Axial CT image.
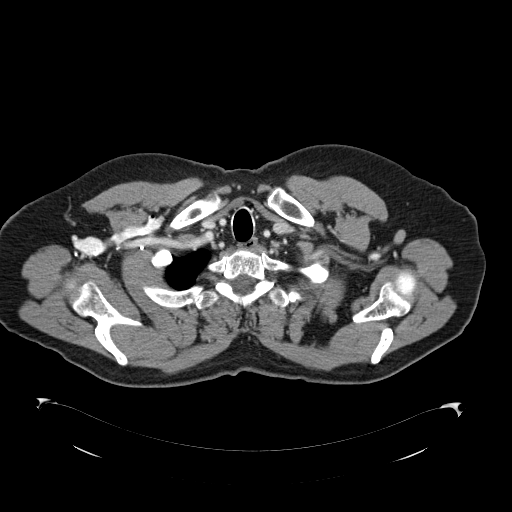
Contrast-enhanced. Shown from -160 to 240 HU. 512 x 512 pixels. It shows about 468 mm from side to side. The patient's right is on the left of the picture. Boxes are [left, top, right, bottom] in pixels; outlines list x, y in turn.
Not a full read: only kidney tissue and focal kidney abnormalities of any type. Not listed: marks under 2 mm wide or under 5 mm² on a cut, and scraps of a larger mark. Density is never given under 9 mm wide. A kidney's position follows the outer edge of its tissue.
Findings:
This slice is roughly 26 cm above the level of the kidneys and shows no kidney.